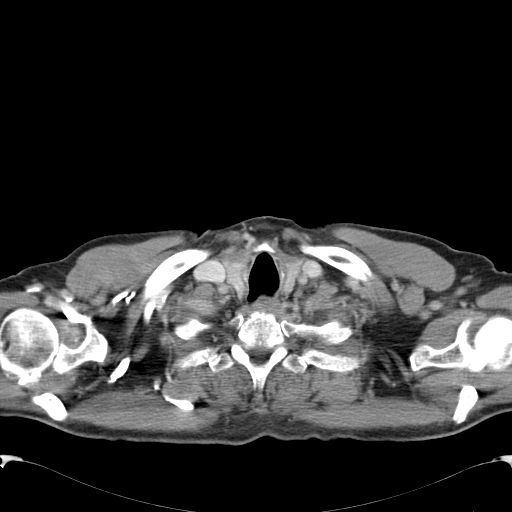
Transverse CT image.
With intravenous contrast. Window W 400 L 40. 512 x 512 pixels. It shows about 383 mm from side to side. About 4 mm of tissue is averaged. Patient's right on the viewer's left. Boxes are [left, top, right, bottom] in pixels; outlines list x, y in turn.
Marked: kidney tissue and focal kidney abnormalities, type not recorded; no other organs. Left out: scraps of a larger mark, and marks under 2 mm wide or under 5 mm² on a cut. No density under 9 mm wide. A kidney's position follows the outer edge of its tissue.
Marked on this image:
The slice lies above the level of the kidneys, by about 25 cm; no kidney tissue is cut.